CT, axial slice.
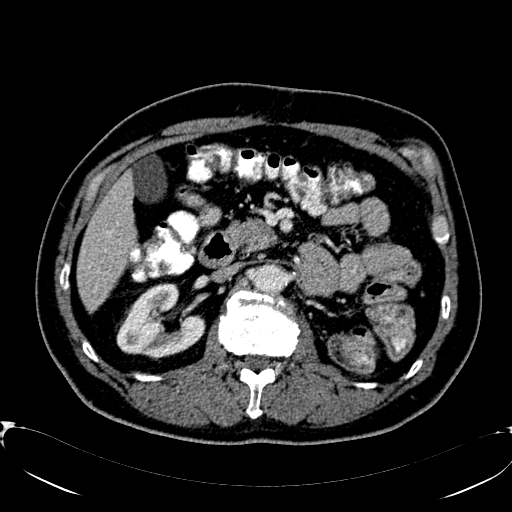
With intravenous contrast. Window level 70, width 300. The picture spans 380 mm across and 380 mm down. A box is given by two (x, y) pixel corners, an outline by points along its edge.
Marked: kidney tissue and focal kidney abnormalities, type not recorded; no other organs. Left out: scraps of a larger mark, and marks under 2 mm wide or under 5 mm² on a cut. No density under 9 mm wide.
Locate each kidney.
Right kidney (115, 282)-(207, 360), at the level of its interpolar region. The left kidney is absent.
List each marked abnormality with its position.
No focal abnormality is marked in the right kidney on this image.